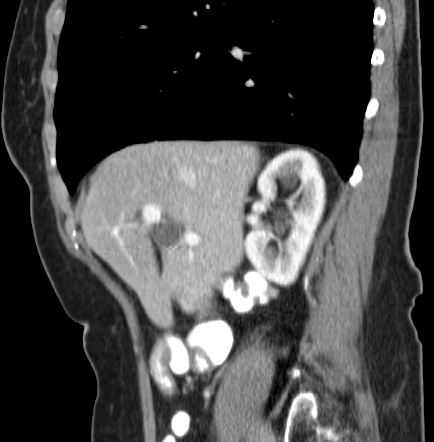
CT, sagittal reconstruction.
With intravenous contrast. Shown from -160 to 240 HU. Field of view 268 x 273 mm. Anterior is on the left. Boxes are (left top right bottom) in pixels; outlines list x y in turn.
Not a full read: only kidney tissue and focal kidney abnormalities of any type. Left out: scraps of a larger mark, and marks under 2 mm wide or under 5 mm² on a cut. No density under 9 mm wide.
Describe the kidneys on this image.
Right kidney tissue: (244 144 327 287).
The right kidney shows no marked abnormality here.